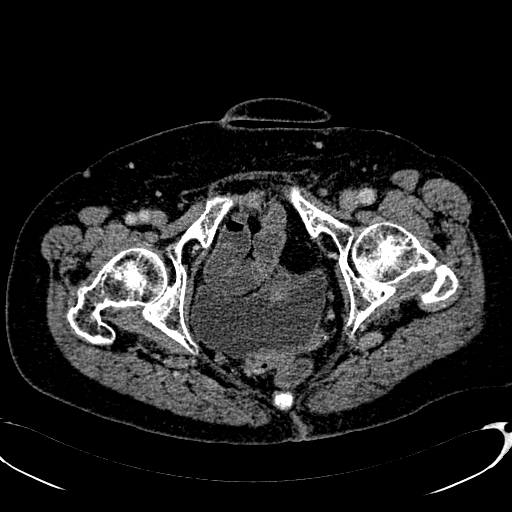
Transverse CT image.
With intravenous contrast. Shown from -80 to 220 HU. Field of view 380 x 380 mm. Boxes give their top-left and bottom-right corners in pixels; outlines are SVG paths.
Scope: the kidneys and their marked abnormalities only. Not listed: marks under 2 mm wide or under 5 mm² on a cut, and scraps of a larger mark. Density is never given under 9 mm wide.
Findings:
This slice is about 13 cm below the level of the kidneys and shows no kidney.